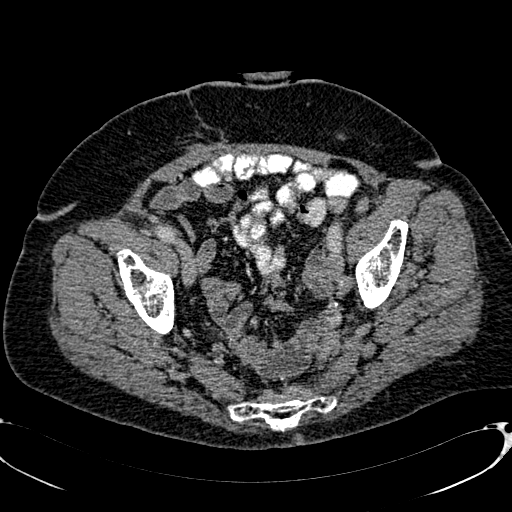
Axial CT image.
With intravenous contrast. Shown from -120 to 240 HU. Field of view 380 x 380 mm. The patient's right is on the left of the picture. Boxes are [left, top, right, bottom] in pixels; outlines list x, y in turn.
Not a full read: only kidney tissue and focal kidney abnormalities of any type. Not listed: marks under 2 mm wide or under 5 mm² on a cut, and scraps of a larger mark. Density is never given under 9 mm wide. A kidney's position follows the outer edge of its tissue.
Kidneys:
The slice lies below the level of the kidneys, by about 8 cm; no kidney tissue is cut.